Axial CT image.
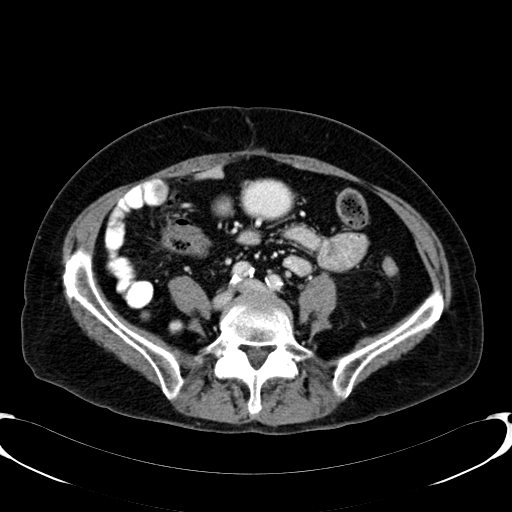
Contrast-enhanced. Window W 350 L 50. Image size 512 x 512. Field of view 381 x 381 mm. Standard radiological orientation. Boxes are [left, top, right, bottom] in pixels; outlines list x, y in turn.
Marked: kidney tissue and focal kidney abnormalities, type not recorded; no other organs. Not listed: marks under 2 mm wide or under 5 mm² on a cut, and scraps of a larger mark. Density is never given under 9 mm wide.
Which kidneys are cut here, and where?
This slice is less than 3 cm below the level of the kidney and shows no kidney.
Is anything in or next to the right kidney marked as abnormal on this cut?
No.
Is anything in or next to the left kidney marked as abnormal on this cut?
No.